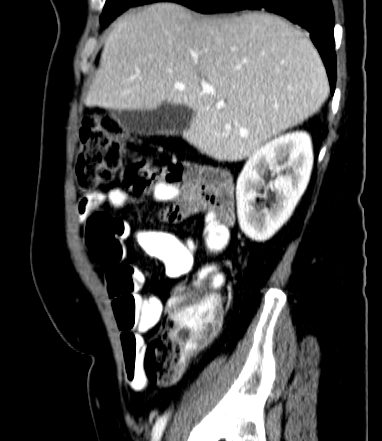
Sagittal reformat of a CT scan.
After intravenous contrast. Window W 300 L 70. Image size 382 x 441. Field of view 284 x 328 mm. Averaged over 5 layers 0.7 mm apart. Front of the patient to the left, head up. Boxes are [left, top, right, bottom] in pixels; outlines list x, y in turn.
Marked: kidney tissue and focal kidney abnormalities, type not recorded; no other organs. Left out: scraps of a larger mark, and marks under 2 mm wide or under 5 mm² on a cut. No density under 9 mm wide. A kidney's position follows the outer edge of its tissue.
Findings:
Right kidney [233, 129, 316, 244].
The right kidney shows no marked lesion here.